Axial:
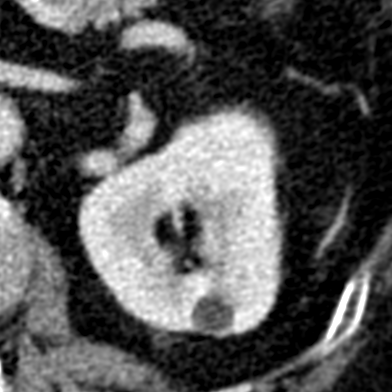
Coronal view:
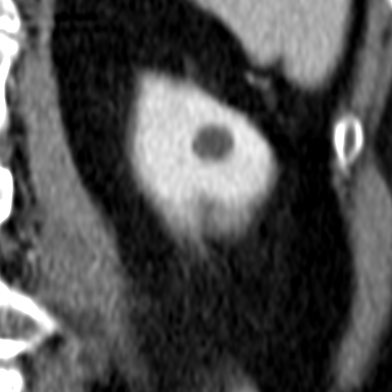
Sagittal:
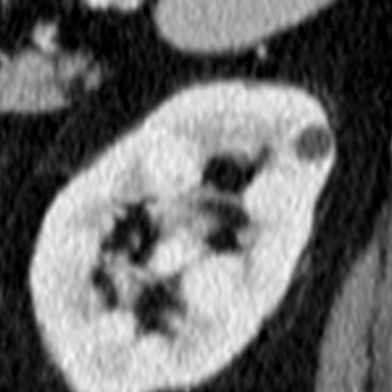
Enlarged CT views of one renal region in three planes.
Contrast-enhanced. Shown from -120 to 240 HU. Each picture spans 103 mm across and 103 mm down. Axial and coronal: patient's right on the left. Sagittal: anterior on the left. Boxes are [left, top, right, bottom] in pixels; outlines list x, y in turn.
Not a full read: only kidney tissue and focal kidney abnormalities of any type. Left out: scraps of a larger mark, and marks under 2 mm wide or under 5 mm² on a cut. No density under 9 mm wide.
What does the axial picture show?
Left kidney tissue: outline [212, 111, 250, 111, 272, 130, 277, 140, 277, 186, 274, 190, 274, 210, 277, 214, 277, 230, 280, 234, 280, 258, 277, 262, 277, 288, 265, 311, 266, 313, 273, 315, 260, 316, 250, 331, 240, 331, 229, 337, 220, 337, 218, 331, 230, 324, 232, 304, 218, 292, 198, 302, 193, 312, 195, 331, 167, 331, 160, 326, 152, 326, 144, 318, 133, 313, 114, 294, 95, 262, 91, 262, 88, 257, 80, 236, 80, 206, 83, 201, 88, 200, 101, 182, 165, 150, 181, 129], at the level of its upper third.
| Finding | Site and notes | Size | Density | Location |
|---|---|---|---|---|
| focal lesion, left kidney | posterior part | 12 by 10 mm | average density 0 HU, near water density | [191, 290, 234, 333] |
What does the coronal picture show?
The left renal parenchyma is at [129, 75, 274, 220].
| Finding | Site and notes | Size | Density | Location |
|---|---|---|---|---|
| focal lesion, left kidney | - | 11 by 10 mm | - | [191, 123, 235, 166] |
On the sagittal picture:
Left kidney tissue: outline [232, 83, 243, 84, 249, 89, 254, 89, 262, 83, 293, 85, 312, 96, 323, 109, 327, 119, 327, 128, 311, 127, 305, 130, 294, 144, 296, 154, 308, 163, 317, 163, 330, 152, 334, 154, 334, 162, 324, 194, 316, 206, 312, 236, 287, 288, 241, 352, 229, 364, 215, 371, 203, 381, 190, 387, 165, 387, 155, 391, 74, 391, 47, 345, 38, 324, 30, 295, 29, 280, 32, 260, 42, 217, 66, 183, 78, 171, 132, 129, 153, 108, 189, 84].
| Finding | Site and notes | Size | Density | Location |
|---|---|---|---|---|
| focal lesion, left kidney | under 5 mm on this cut | - | - | [243, 76, 261, 92] |
| focal lesion, left kidney | posterior upper third | 10 by 9 mm | - | [292, 124, 333, 166] |
The focal lesion at [191, 290, 234, 333] (axial), [191, 123, 235, 166] (coronal) and [292, 124, 333, 166] (sagittal) is one and the same: left kidney, posterior upper third, 10 mm wide, 10 mm deep and 10 mm tall on these cuts.